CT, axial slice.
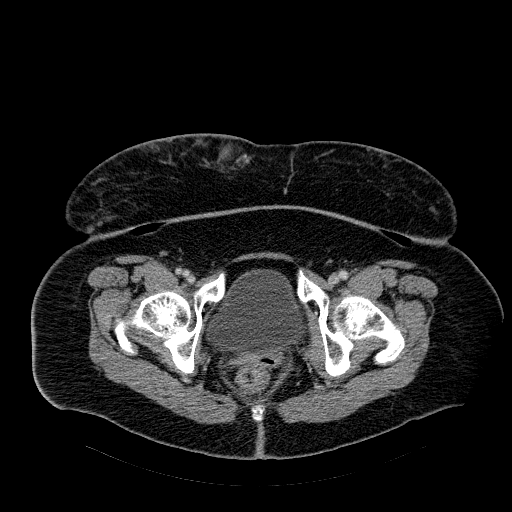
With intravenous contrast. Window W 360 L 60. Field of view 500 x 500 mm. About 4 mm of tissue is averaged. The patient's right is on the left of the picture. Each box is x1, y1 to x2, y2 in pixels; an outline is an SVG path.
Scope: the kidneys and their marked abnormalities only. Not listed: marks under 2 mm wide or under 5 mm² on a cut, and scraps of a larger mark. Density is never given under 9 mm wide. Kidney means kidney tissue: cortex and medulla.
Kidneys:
No kidney is on this slice, which lies roughly 22 cm below the level of the kidneys.